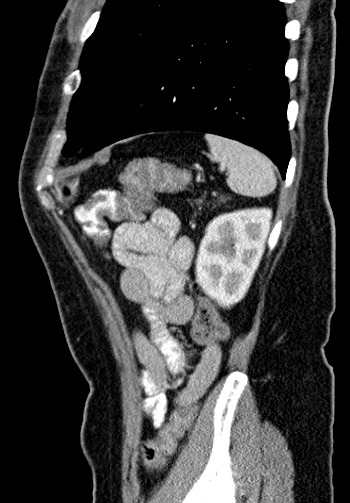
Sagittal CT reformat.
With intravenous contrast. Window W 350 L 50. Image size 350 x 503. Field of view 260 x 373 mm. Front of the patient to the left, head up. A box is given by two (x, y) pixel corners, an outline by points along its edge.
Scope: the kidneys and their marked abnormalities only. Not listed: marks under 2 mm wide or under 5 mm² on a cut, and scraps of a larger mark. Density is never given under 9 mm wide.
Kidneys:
Left kidney tissue: outline (248, 210) (263, 210) (270, 214) (271, 216) (268, 233) (265, 240) (264, 250) (256, 267) (254, 278) (248, 285) (244, 295) (236, 303) (230, 306) (223, 306) (217, 303) (206, 292) (198, 278) (197, 265) (200, 249) (202, 246) (205, 233) (214, 219) (225, 214).
The left kidney shows no marked abnormality here.